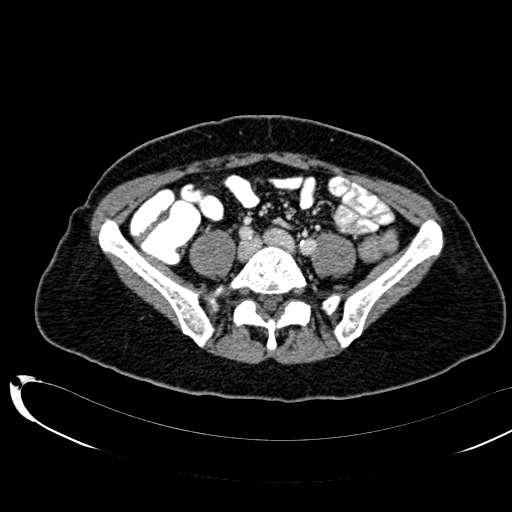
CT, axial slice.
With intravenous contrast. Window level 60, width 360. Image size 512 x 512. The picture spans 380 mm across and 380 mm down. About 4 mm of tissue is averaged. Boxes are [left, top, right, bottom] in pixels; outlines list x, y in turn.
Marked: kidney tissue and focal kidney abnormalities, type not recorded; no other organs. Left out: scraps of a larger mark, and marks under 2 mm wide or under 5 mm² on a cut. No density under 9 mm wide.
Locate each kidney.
This slice is about 4 cm below the level of the kidneys and shows no kidney.
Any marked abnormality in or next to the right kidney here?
No.
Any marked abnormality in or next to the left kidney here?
No.